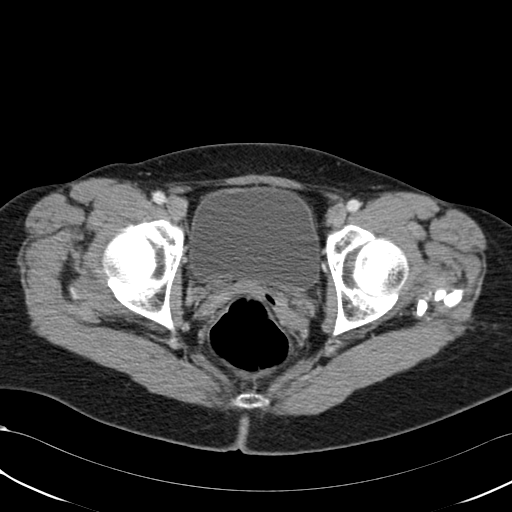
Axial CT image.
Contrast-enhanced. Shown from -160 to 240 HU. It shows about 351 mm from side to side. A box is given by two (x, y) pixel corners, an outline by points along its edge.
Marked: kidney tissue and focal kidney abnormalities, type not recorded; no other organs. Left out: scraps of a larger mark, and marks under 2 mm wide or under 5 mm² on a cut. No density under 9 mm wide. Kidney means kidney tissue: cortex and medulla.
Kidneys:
No kidney is on this slice, which lies roughly 17 cm below the level of the kidneys.